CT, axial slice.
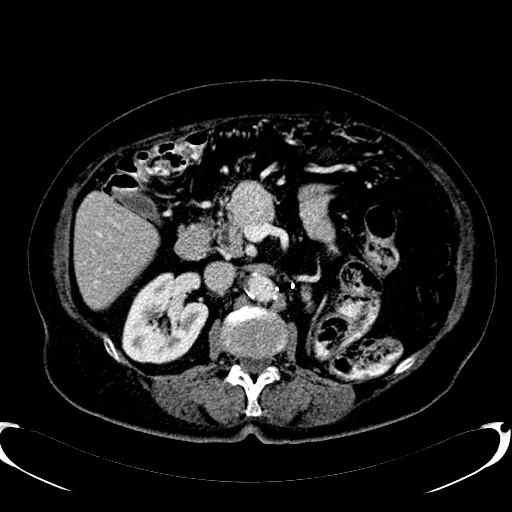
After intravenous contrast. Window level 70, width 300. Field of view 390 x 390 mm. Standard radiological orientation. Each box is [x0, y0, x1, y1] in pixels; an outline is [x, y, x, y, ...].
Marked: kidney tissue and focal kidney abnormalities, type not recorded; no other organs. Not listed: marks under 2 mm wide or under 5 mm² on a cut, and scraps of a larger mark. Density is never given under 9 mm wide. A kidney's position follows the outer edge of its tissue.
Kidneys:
Right kidney [121, 271, 210, 366]. There is no left kidney.
The right kidney shows no marked lesion here.